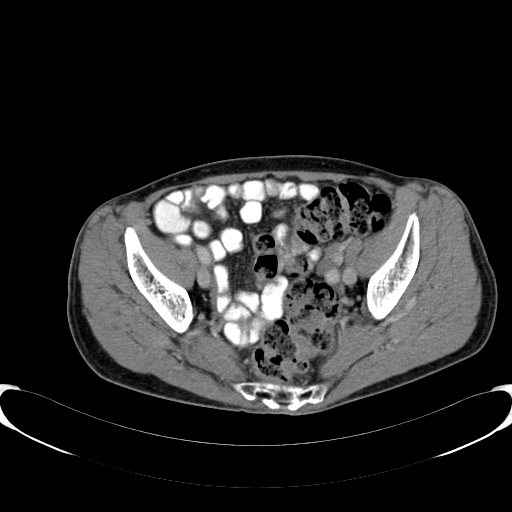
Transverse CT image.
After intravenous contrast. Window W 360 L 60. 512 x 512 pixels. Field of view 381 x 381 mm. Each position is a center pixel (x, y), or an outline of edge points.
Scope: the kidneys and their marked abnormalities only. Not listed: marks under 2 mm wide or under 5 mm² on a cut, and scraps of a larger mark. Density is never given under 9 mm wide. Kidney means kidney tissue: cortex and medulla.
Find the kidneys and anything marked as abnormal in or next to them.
The slice lies below the level of the kidneys, by roughly 9 cm; no kidney tissue is cut.